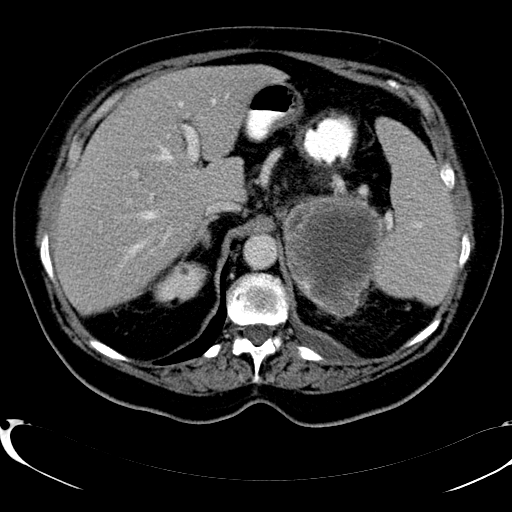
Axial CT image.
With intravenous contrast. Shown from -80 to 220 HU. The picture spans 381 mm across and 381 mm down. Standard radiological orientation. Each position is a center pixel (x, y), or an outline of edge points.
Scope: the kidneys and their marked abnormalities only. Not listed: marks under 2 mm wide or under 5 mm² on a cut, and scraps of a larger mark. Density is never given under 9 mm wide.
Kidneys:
Right kidney tissue: outline (180, 263) (191, 263) (192, 265) (203, 267) (206, 270) (206, 277) (204, 278) (203, 284) (200, 287) (198, 293) (195, 296) (188, 298) (187, 300) (181, 300) (178, 297) (176, 297) (173, 300) (164, 302) (157, 300) (155, 293) (156, 285) (160, 281) (162, 281), at the level of its upper pole. No left kidney tissue is outlined on this cut, only the mass.
The right kidney has a lesion of 8 mm, anterior part, at center (185, 271). Mass next to the left kidney, 90 mm, outline (319, 195) (339, 195) (361, 201) (369, 205) (377, 213) (382, 225) (382, 234) (379, 241) (379, 246) (373, 259) (370, 273) (361, 298) (353, 308) (344, 314) (325, 311) (316, 305) (306, 291) (298, 283) (288, 263) (287, 247) (285, 240) (285, 226) (287, 214) (293, 206) (302, 200); more likely adrenal than renal; mean about 35 HU.
Impression: one marked lesion and a mass next to the left kidney on this image.